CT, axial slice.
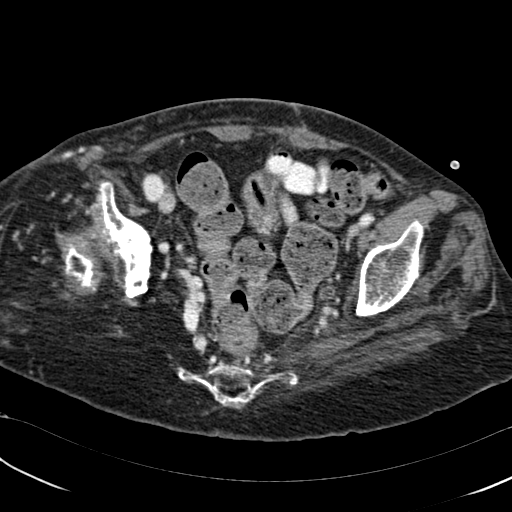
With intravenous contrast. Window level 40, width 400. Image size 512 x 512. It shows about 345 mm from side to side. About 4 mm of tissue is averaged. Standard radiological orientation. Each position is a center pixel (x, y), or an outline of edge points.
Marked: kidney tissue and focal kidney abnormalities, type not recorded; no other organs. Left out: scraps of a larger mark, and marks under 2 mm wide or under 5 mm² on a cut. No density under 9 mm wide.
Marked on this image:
The slice lies below the level of the kidney, by about 14 cm; no kidney tissue is cut.